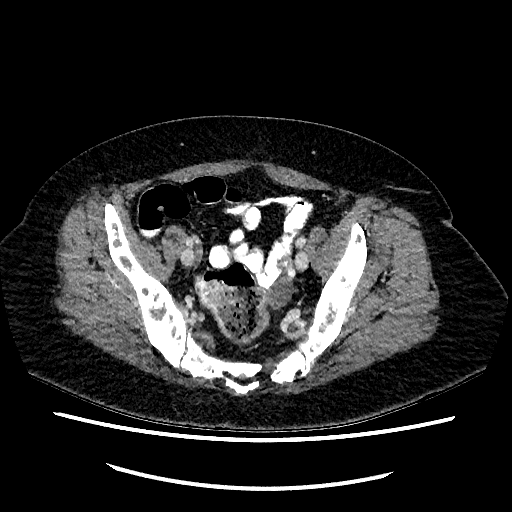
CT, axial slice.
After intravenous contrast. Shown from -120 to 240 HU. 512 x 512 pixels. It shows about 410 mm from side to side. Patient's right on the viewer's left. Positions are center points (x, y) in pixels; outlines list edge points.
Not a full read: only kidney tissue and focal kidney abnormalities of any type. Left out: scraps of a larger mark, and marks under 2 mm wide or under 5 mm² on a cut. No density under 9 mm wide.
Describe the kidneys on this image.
This slice is about 7 cm below the level of the kidneys and shows no kidney.